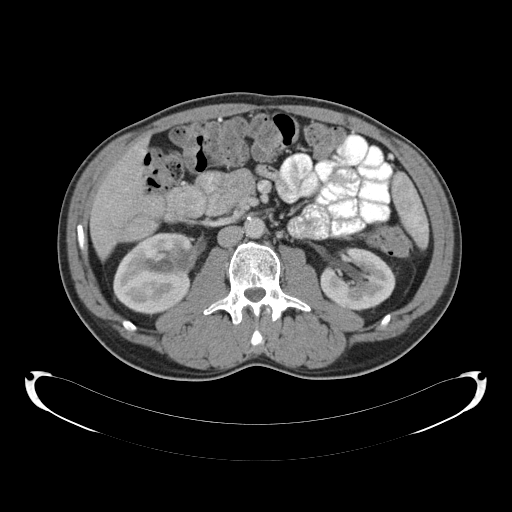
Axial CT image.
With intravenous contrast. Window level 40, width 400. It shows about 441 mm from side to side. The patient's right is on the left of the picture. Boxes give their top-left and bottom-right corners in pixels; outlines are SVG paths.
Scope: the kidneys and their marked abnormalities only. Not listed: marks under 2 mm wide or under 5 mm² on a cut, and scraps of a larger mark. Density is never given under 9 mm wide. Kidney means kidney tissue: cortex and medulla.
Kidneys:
Right kidney x1=111 y1=231 x2=198 y2=315; the slice crosses its mid portion. Left kidney tissue: x1=320 y1=246 x2=397 y2=312; the slice crosses its mid portion.
The right kidney has a lesion of 1.1 x 0.8 cm, anteromedial part, at x1=172 y1=245 x2=186 y2=259.